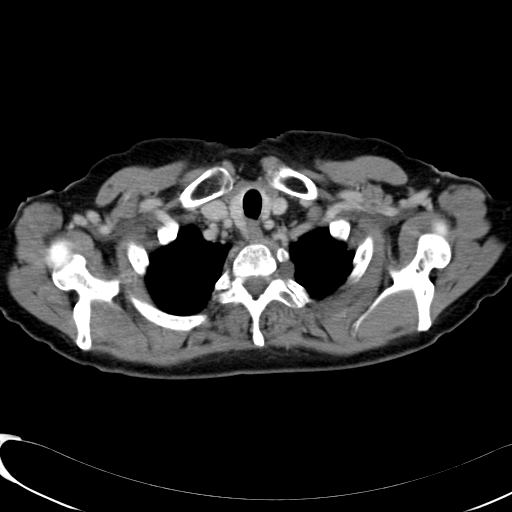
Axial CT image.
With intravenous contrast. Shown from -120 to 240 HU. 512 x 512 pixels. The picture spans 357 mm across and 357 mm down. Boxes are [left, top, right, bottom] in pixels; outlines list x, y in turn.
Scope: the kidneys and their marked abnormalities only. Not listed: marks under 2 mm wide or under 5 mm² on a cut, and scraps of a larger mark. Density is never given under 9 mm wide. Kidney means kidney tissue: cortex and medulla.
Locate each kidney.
The slice lies above the level of the kidneys, by roughly 24 cm; no kidney tissue is cut.
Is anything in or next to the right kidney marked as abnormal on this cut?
No.
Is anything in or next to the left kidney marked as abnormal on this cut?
No.